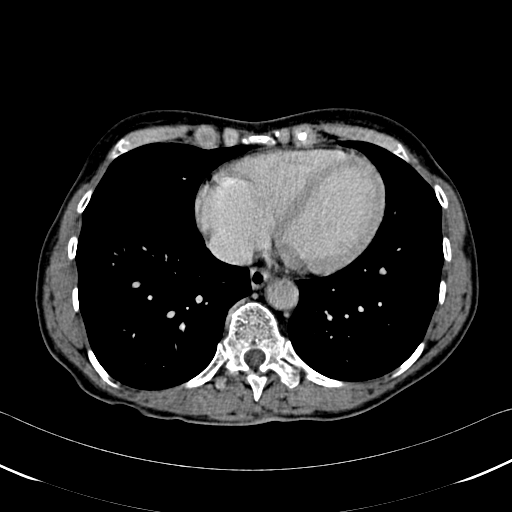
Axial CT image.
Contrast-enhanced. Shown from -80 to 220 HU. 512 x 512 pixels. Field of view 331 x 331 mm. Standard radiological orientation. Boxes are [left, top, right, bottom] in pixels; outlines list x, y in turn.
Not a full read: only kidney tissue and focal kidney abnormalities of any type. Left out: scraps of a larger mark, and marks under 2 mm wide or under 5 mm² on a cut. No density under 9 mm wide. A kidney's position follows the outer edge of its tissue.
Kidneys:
This slice is roughly 7 cm above the level of the kidneys and shows no kidney.